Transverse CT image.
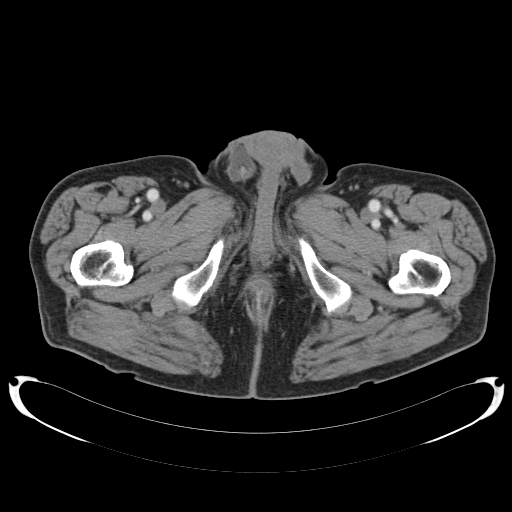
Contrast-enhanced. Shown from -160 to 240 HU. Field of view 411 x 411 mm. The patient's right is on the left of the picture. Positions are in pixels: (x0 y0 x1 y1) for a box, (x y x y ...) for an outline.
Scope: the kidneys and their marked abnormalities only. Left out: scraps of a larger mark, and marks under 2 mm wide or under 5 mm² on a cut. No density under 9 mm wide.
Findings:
This slice is about 22 cm below the level of the kidneys and shows no kidney.